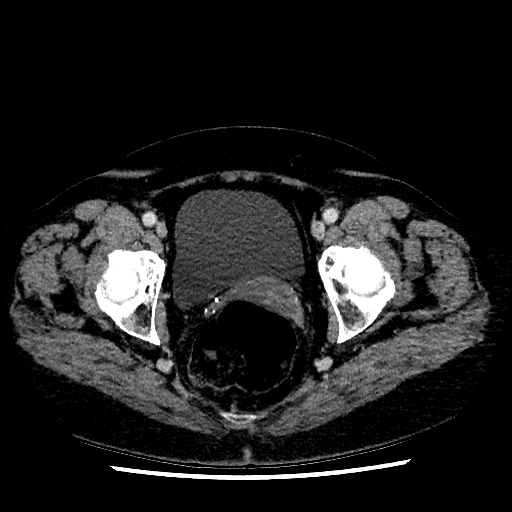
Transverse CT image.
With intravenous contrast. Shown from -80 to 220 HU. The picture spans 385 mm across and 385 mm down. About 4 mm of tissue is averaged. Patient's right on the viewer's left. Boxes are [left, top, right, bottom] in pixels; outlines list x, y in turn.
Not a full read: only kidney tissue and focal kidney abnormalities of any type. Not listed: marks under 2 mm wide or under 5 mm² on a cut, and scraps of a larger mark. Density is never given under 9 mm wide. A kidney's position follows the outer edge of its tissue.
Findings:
The slice lies below the level of the kidneys, by about 16 cm; no kidney tissue is cut.